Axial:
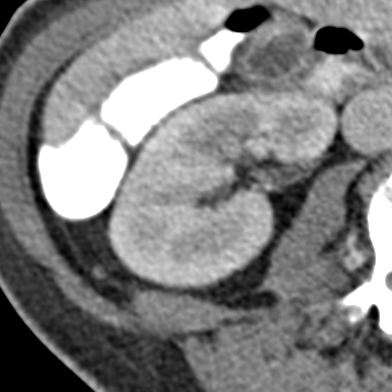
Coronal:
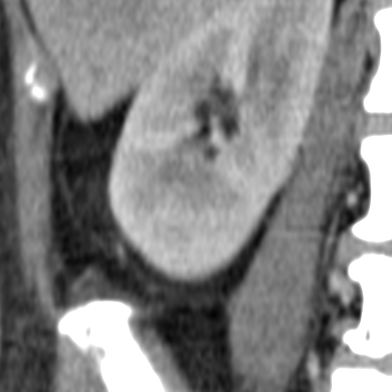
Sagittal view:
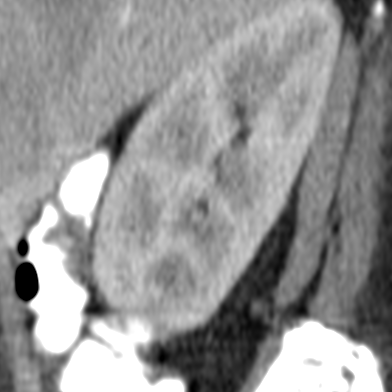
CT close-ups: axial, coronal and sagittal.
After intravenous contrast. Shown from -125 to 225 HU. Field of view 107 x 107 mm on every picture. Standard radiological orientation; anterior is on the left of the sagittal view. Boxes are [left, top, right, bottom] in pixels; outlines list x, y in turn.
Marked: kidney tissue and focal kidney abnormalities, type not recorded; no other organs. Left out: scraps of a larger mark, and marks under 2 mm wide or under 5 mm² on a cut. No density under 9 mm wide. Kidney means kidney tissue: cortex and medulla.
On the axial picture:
Right kidney tissue: [104, 89, 340, 292].
The right kidney shows no marked focal abnormality here.
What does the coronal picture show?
Right kidney [105, 0, 334, 283].
No focal abnormality is recorded in the right kidney on this cut.
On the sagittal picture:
Right kidney tissue: [92, 0, 344, 339].
The right kidney shows no marked focal abnormality here.